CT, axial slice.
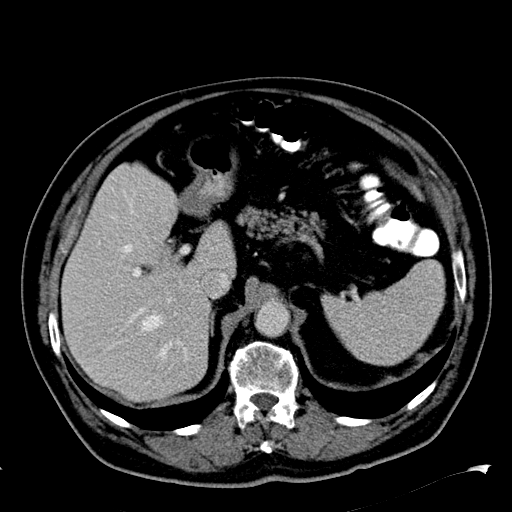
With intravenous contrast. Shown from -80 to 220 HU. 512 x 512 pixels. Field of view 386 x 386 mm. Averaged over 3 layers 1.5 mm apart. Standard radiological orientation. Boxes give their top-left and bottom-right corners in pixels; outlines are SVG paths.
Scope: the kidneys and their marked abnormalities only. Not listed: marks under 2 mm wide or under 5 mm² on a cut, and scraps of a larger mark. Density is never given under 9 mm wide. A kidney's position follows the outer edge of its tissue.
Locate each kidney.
This slice is about 3 cm above the level of the kidney and shows no kidney.
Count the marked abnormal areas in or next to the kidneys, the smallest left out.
None.